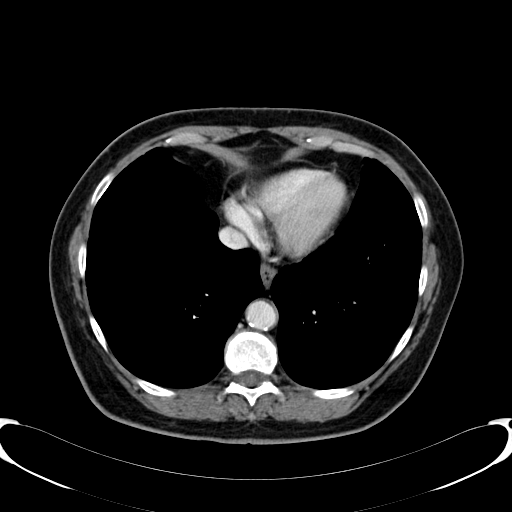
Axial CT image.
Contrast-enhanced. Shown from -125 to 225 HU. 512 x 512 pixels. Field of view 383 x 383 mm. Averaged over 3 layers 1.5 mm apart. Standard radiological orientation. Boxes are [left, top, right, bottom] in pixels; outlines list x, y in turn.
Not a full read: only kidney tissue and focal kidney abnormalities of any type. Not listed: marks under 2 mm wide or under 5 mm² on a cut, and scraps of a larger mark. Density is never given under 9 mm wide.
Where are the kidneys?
This slice is about 7 cm above the level of the kidneys and shows no kidney.
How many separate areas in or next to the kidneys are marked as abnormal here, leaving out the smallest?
None.